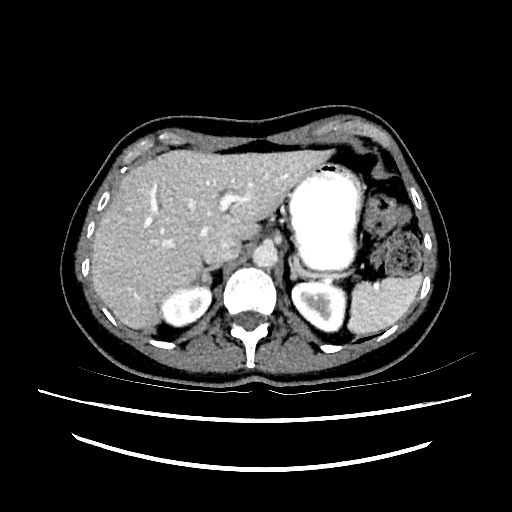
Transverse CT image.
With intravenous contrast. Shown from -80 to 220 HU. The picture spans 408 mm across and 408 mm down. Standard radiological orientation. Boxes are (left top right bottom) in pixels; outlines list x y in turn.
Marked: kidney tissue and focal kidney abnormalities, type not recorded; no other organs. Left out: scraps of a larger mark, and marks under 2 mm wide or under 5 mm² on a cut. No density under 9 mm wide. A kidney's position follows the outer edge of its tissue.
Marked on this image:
Right kidney tissue: (158 285 214 328), at the level of its upper third. The left renal parenchyma is at (289 282 349 334), cut through its upper third.
No focal abnormality is marked in either kidney on this image.